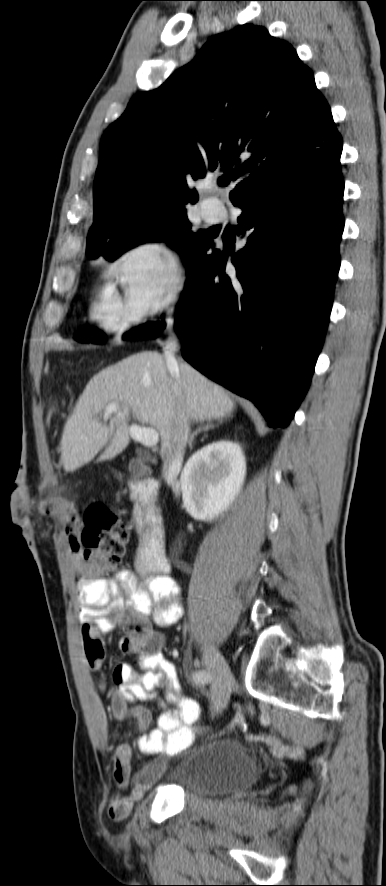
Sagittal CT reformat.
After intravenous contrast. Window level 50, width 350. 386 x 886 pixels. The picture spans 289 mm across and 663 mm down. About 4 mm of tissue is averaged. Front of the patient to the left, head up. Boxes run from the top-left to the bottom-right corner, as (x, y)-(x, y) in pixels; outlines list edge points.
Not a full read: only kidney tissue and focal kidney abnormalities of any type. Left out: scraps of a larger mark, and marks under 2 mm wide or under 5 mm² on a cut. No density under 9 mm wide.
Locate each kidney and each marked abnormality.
Right kidney (177, 437)-(247, 523).
The right kidney shows no marked focal lesion here.